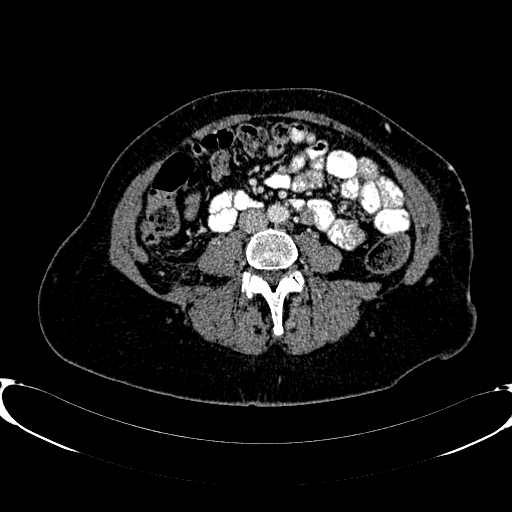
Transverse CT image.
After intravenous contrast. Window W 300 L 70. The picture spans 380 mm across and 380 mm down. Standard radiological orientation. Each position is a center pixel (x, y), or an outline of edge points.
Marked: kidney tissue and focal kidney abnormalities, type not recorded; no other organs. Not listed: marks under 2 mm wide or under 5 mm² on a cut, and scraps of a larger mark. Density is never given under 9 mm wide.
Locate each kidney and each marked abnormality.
No kidney is on this slice, which lies less than 3 cm below the level of the kidneys.